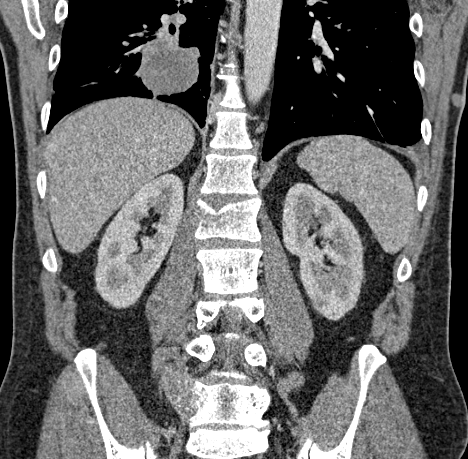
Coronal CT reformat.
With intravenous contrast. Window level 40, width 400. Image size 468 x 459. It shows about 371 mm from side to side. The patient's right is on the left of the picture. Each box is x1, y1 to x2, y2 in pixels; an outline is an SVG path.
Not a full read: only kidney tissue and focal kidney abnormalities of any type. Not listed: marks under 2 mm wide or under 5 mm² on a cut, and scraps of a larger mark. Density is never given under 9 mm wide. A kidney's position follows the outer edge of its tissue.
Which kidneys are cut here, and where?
Right kidney x1=93 y1=172 x2=186 y2=310. Left kidney tissue: x1=280 y1=181 x2=365 y2=322.
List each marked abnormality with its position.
The left kidney has an abnormality of 10 x 7 mm, medial lower pole, at x1=311 y1=296 x2=325 y2=307.
No abnormality is recorded in the right kidney on this cut.